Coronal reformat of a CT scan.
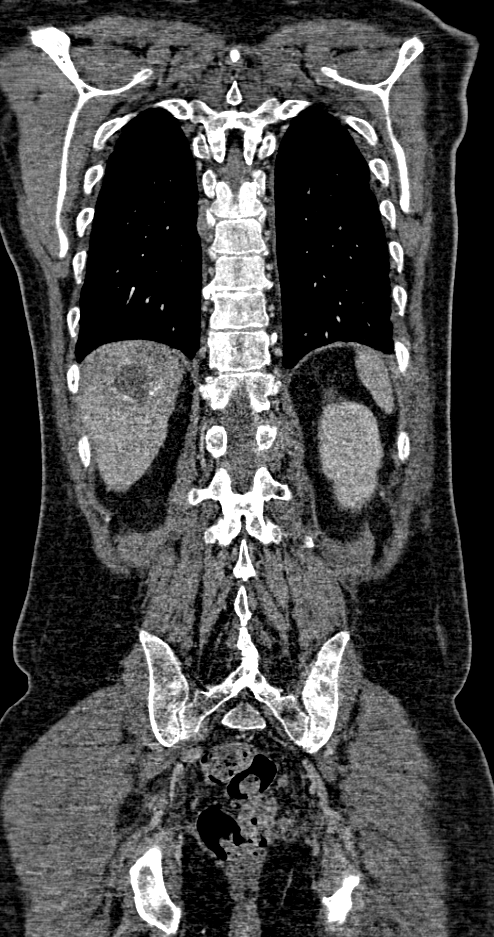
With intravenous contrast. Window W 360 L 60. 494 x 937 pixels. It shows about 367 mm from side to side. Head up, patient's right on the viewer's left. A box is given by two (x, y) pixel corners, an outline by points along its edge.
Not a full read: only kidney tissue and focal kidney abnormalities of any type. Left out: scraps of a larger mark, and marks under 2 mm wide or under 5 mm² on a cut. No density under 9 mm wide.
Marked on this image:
The right kidney is not seen on this cut. Left kidney tissue: (315, 399)-(386, 510).
No focal lesion is recorded in the left kidney on this cut.